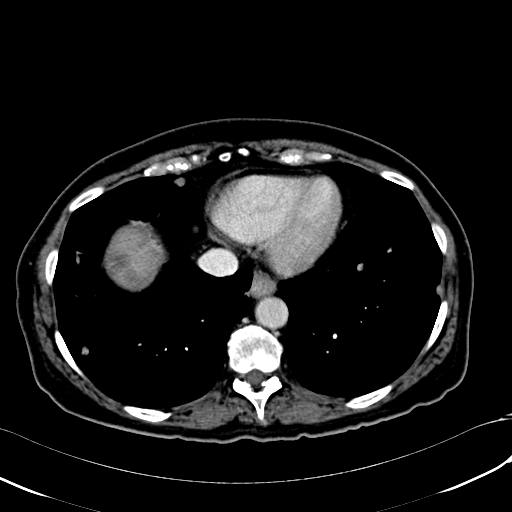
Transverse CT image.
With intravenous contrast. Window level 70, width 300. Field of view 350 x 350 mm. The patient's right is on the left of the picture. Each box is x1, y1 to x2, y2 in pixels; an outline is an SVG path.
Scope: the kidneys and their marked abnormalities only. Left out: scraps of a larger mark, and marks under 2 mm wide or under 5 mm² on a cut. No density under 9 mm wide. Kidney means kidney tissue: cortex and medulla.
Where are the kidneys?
This slice is roughly 6 cm above the level of the kidneys and shows no kidney.
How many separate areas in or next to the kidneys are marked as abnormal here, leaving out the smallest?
None.